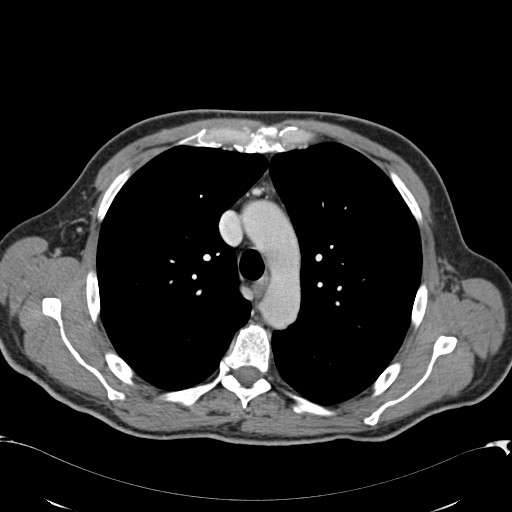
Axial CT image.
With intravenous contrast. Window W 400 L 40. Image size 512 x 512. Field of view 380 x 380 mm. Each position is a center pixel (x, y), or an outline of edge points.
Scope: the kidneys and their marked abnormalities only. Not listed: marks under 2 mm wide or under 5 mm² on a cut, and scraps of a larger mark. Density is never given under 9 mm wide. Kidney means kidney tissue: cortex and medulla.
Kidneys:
This slice is roughly 17 cm above the level of the kidneys and shows no kidney.